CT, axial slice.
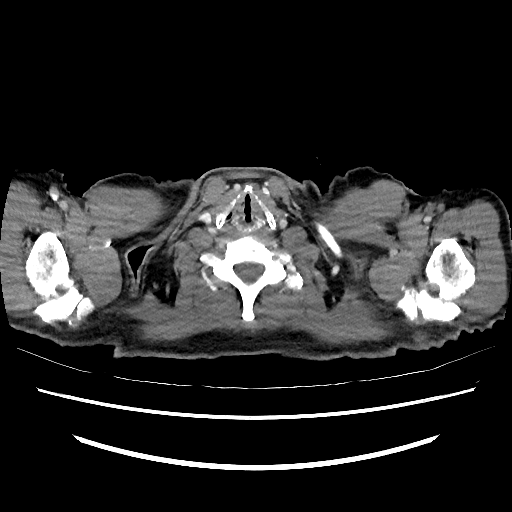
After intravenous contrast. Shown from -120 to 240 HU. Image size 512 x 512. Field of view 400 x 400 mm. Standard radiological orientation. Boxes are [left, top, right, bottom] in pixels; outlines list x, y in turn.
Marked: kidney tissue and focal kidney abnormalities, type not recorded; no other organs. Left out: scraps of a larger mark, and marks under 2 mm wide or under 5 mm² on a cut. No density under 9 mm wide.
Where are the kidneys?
No kidney is on this slice, which lies about 26 cm above the level of the kidneys.
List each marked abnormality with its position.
None.